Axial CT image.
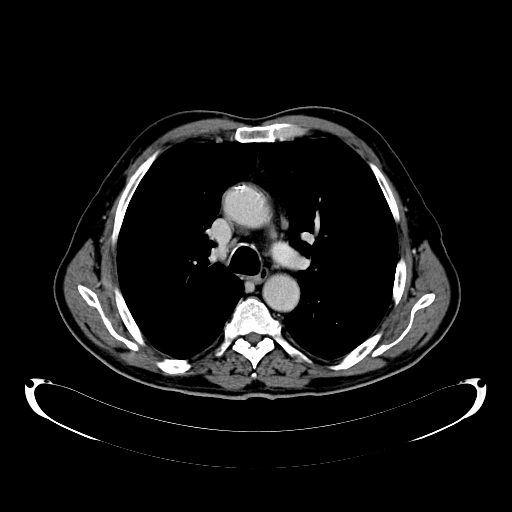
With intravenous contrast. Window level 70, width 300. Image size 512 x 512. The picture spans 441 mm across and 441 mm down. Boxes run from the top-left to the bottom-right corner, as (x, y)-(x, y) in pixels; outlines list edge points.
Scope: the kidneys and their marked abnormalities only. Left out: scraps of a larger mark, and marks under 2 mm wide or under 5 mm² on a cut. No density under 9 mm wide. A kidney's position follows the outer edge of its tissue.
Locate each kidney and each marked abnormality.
The slice lies above the level of the kidneys, by about 17 cm; no kidney tissue is cut.